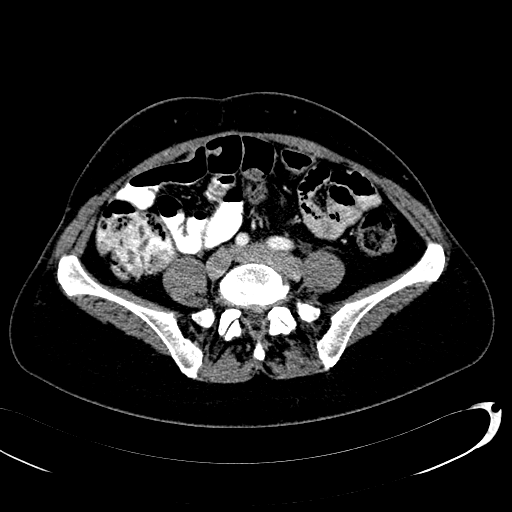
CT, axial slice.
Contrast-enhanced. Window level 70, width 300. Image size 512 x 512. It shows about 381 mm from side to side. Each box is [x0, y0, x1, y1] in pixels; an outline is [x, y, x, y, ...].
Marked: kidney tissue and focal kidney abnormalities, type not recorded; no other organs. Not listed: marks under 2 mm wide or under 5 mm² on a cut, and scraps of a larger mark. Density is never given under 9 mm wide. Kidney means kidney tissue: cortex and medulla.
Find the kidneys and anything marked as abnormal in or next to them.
This slice is roughly 4 cm below the level of the kidneys and shows no kidney.